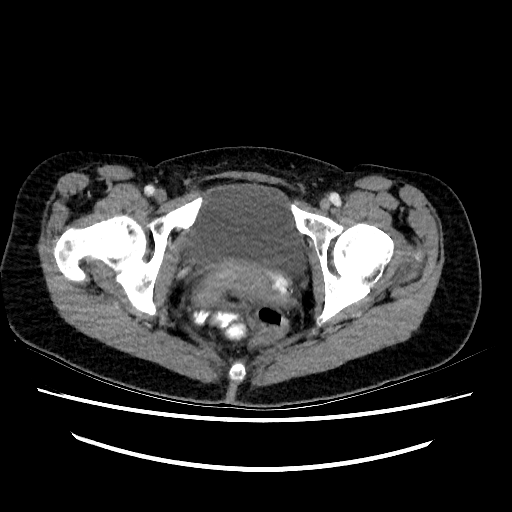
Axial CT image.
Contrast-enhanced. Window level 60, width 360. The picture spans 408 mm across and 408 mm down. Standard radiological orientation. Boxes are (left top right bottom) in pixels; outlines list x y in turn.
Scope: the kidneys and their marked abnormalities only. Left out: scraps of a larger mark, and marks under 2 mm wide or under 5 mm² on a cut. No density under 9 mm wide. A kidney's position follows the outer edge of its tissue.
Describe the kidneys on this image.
This slice is about 20 cm below the level of the kidneys and shows no kidney.